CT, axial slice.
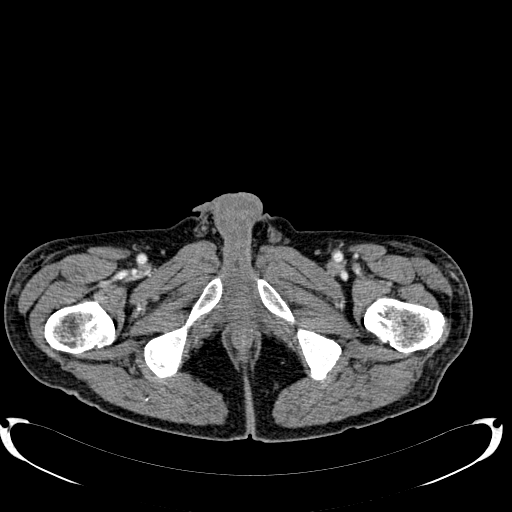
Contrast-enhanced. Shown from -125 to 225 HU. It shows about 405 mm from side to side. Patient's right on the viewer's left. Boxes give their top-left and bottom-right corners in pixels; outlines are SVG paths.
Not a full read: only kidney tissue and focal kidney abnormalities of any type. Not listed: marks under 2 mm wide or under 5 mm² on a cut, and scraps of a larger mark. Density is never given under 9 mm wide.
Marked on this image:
This slice is roughly 20 cm below the level of the kidney and shows no kidney.